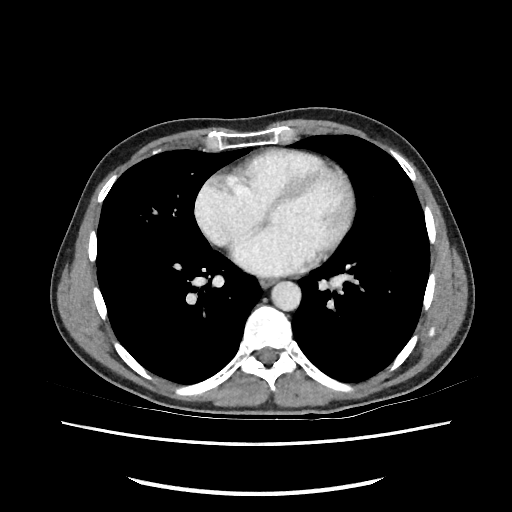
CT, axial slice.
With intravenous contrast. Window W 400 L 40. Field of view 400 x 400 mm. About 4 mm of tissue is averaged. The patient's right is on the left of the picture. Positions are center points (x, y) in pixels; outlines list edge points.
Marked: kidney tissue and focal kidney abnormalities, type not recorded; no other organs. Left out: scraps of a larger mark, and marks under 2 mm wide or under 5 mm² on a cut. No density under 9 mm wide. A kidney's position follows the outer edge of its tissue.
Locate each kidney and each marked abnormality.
No kidney is on this slice, which lies about 11 cm above the level of the kidneys.